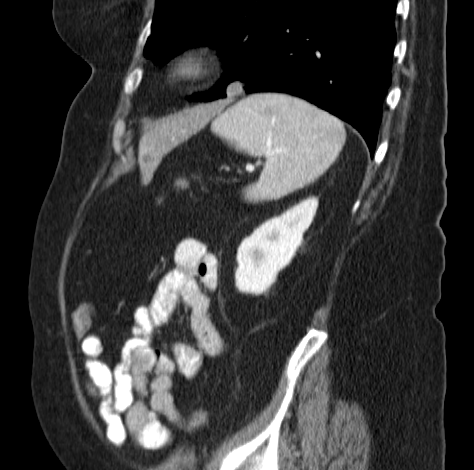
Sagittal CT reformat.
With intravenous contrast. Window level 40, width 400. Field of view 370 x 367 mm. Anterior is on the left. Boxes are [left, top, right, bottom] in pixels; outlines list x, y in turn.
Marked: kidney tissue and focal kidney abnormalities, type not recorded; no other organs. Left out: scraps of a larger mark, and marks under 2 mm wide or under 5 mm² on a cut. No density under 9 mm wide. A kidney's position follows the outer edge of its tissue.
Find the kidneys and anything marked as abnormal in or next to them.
The left renal parenchyma is at [234, 196, 319, 297].
No abnormality is recorded in the left kidney on this cut.